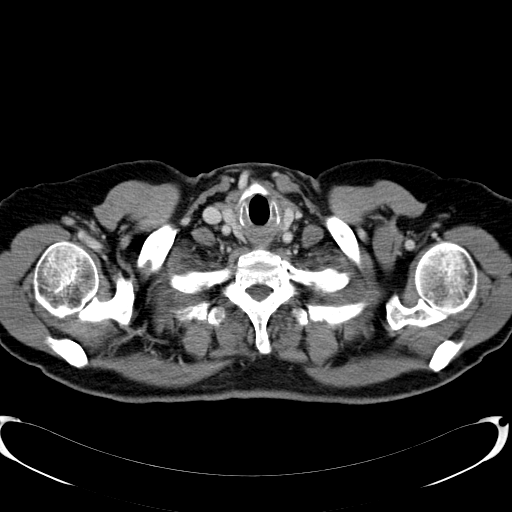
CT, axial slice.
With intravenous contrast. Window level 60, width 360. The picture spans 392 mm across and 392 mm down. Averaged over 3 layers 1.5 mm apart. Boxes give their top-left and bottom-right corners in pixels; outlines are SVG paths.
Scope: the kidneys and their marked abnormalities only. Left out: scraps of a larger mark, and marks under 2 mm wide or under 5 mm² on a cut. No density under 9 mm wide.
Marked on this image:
No kidney is on this slice, which lies about 27 cm above the level of the kidneys.